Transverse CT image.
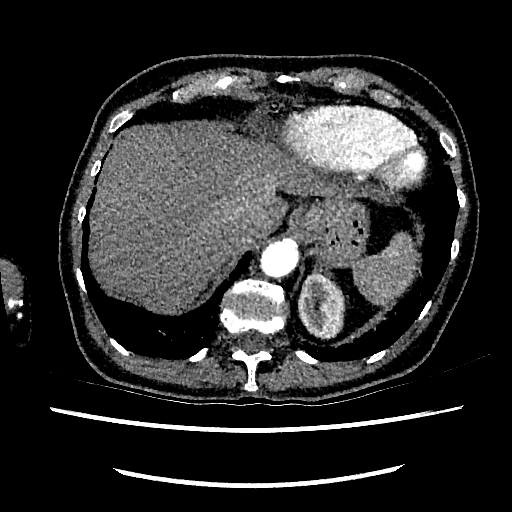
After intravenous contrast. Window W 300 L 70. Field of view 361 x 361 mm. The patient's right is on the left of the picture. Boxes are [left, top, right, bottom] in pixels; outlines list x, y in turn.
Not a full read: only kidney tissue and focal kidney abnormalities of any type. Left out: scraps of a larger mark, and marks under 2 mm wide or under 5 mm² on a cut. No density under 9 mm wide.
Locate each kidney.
No right kidney on this image. Left kidney tissue: outline [309, 276, 325, 276, 331, 283, 340, 290, 343, 296, 344, 312, 342, 317, 342, 327, 333, 337, 318, 338, 314, 336, 305, 326, 304, 322, 301, 320, 298, 309, 298, 300, 303, 284, 308, 279]; the slice crosses its upper third.
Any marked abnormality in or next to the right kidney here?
No.
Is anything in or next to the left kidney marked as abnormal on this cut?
No. No focal abnormality is recorded in the left kidney on this cut.